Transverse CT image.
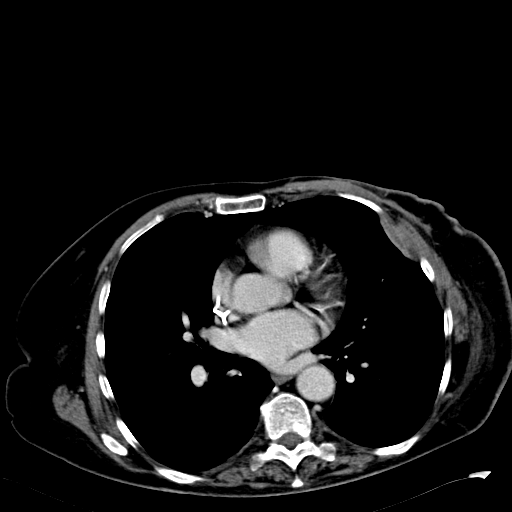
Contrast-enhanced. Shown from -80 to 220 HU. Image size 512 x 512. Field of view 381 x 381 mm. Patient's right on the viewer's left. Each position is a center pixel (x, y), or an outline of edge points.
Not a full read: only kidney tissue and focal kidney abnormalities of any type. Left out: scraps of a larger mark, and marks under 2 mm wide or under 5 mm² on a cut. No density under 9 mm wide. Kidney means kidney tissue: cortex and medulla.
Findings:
No kidney is on this slice, which lies roughly 9 cm above the level of the kidneys.